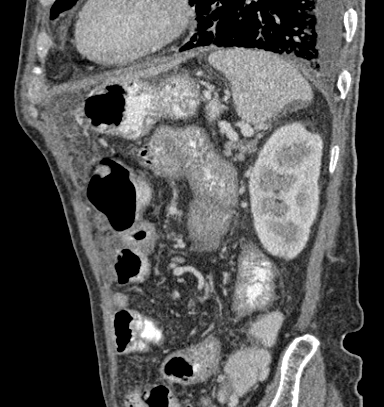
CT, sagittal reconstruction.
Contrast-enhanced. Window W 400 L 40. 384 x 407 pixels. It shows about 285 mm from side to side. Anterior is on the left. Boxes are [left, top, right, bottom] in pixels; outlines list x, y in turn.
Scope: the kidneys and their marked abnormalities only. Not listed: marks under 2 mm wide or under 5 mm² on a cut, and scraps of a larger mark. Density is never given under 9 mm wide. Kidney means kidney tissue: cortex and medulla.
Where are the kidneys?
Left kidney tissue: [247, 121, 324, 262].
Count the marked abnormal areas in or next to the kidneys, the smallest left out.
One.
- Left renal abnormality, at [280, 253, 289, 259]; smaller than 5 mm in this plane.